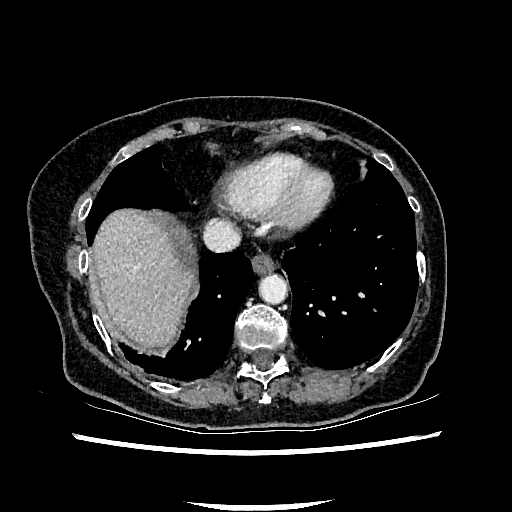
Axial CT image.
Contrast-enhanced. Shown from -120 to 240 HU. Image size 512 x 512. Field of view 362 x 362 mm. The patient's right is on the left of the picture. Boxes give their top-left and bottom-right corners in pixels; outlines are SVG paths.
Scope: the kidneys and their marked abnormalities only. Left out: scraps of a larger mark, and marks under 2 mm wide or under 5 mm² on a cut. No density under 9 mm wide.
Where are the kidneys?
This slice is about 6 cm above the level of the kidneys and shows no kidney.
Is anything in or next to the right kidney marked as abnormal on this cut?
No.
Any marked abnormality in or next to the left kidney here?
No.